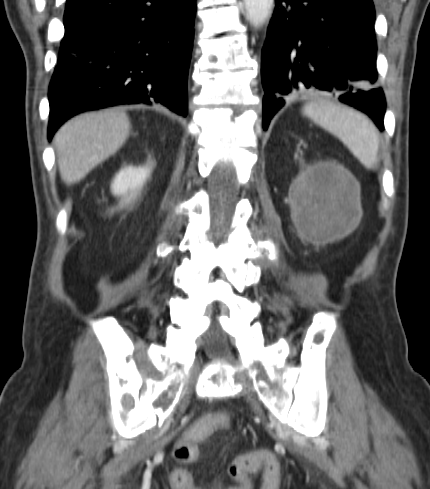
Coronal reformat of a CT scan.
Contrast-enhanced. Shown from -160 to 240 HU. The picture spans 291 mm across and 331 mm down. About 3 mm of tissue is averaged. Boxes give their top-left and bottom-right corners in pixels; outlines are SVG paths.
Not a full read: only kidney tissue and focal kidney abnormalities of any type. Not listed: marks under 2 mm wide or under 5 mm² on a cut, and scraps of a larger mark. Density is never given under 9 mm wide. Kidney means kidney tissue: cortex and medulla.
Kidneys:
The right renal parenchyma is at x1=110 y1=165 x2=150 y2=201. No left kidney tissue is outlined on this cut, only the abnormality.
[{"finding": "abnormality", "kidney": "left", "size": "57 x 52 mm", "density": "about 35 HU inside", "location": "outline M320 162H335L341 164L347 168L351 174L357 179L360 186L359 191L361 194L359 196L363 214L361 216L360 223L350 234L342 239H338L324 246L310 243L299 236L295 229L296 227L293 223V212L288 200L290 186L293 180L297 178L302 169L307 165H312Z"}]
The right kidney shows no marked abnormality here.